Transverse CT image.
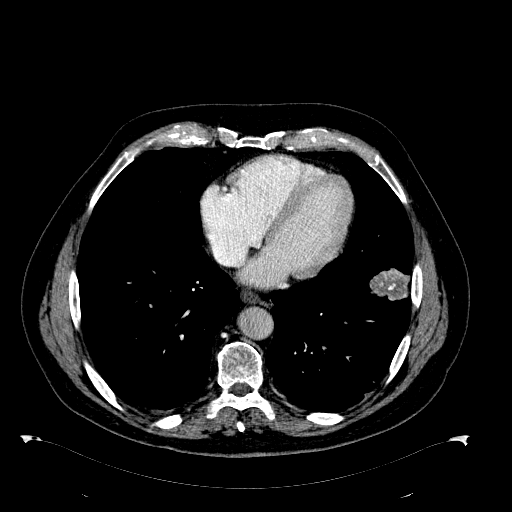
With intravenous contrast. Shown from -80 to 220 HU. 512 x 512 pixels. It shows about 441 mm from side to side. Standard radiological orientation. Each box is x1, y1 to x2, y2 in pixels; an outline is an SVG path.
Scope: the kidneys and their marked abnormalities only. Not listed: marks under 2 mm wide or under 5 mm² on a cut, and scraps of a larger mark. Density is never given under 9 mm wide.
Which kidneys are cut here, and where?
This slice is about 6 cm above the level of the kidneys and shows no kidney.
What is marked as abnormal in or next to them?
None.